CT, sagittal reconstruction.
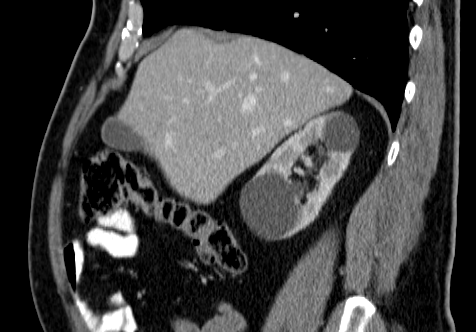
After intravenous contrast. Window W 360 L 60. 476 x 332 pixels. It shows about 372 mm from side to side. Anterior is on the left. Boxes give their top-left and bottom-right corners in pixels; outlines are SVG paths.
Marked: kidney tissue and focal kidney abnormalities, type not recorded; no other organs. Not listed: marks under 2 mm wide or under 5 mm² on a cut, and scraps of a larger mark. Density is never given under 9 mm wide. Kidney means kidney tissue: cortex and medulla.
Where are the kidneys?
Right kidney tissue: in two parts, outline M317 118H322L324 121L323 129L325 131V142H318L310 147L292 165L288 178L289 183L285 182L283 177L275 173H264L262 175H257L265 164H269L273 161L272 158L274 153L288 138L294 135L310 121Z and outline M324 144L334 152H353L348 162L347 168L323 204L316 218L299 231L288 236L283 240H279L283 234L288 232L293 227L298 219L296 202L304 204L308 203L309 196L319 185V171L328 155V153L324 149Z.
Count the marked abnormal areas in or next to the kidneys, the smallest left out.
Three.
5.5 x 5.0 cm abnormality of the right kidney, anterior lower pole, outline M263 173H277L284 177L285 181L288 183L290 182V179H298L305 188L303 195L296 201L298 221L289 232L279 238L276 242H267L251 232L240 213L241 195L245 184L254 177L261 175Z; mean about 10 HU, close to water in density.
Abnormality of the right kidney, at x1=267 y1=158 x2=274 y2=165; only its edge is cut here.
Abnormality of the right kidney, posterior upper pole, 3.7 x 3.0 cm, at x1=320 y1=110 x2=360 y2=154; mean about 10 HU, darker than the nearby kidney tissue (about 95 HU).